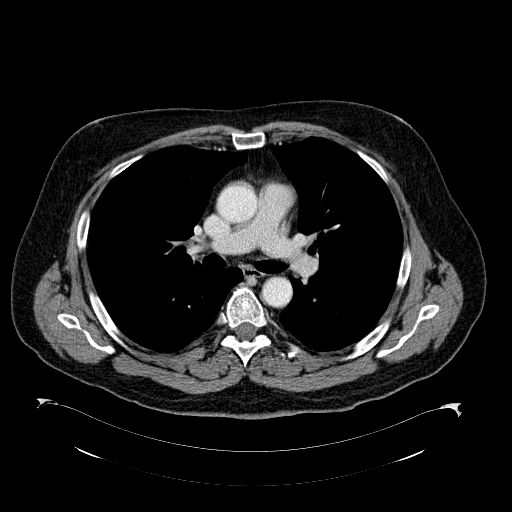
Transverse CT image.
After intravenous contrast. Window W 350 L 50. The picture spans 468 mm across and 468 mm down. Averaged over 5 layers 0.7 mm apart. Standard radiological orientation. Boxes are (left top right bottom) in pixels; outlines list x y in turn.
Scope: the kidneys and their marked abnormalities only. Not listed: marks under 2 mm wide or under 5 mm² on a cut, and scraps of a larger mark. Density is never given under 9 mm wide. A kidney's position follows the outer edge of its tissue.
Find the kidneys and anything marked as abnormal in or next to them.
This slice is roughly 15 cm above the level of the kidneys and shows no kidney.